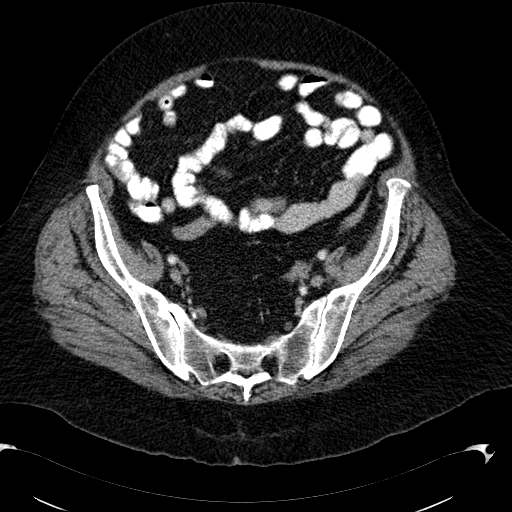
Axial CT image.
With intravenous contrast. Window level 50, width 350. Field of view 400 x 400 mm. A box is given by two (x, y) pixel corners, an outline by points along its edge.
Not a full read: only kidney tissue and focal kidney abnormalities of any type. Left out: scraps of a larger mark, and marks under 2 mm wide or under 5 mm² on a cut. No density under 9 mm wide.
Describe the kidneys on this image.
The slice lies below the level of the kidneys, by about 10 cm; no kidney tissue is cut.